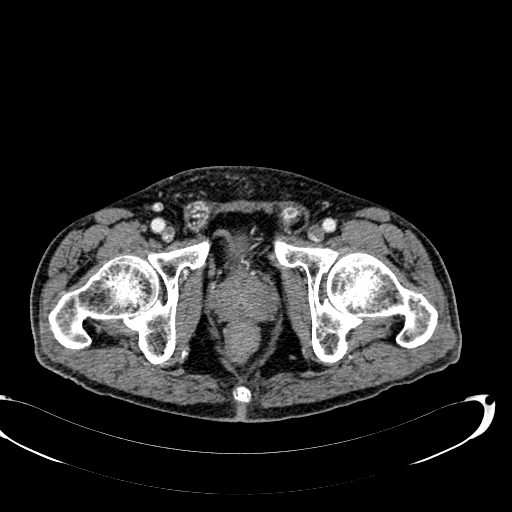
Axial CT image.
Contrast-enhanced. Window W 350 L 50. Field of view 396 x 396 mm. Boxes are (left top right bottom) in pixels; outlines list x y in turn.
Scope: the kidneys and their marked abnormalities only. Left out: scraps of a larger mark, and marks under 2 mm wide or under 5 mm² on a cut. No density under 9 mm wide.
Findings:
No kidney is on this slice, which lies roughly 18 cm below the level of the kidney.